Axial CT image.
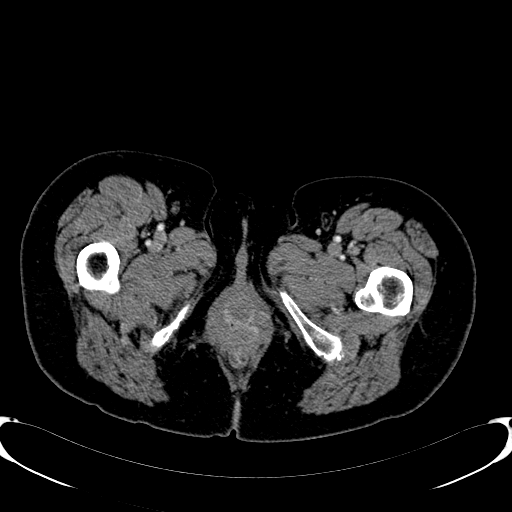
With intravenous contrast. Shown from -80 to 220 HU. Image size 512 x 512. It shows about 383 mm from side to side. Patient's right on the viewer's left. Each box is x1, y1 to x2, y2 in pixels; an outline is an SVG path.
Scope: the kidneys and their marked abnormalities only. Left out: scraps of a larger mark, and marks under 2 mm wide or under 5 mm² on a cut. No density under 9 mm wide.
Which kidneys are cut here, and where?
The slice lies below the level of the kidneys, by about 22 cm; no kidney tissue is cut.
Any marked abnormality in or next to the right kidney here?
No.
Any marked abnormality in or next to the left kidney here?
No.